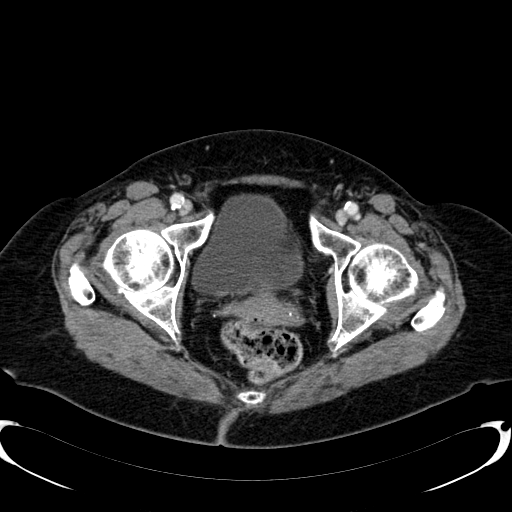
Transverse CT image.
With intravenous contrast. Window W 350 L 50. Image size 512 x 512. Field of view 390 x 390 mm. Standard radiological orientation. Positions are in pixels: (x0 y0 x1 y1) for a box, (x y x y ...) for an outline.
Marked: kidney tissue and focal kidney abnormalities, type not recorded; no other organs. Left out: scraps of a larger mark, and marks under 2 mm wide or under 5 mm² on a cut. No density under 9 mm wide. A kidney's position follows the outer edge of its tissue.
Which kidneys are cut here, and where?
No kidney is on this slice, which lies about 17 cm below the level of the kidney.
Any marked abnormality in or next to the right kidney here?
No.
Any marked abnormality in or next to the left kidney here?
No.